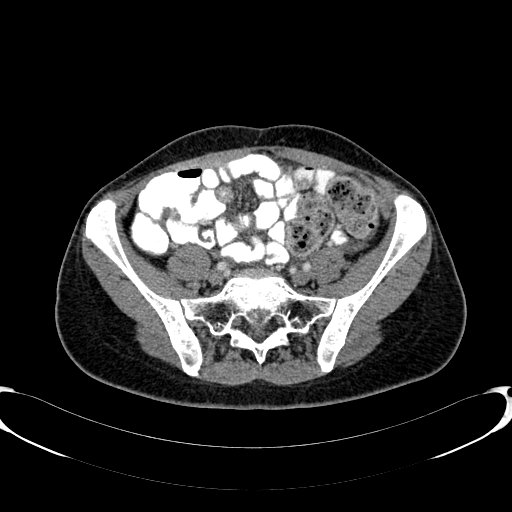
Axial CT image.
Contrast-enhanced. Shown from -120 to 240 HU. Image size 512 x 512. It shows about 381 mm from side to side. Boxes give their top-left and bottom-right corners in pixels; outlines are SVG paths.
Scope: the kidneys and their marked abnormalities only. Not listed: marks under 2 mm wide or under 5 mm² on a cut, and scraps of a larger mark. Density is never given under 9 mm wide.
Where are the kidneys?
This slice is roughly 6 cm below the level of the kidneys and shows no kidney.
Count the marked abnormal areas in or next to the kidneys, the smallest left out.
None.